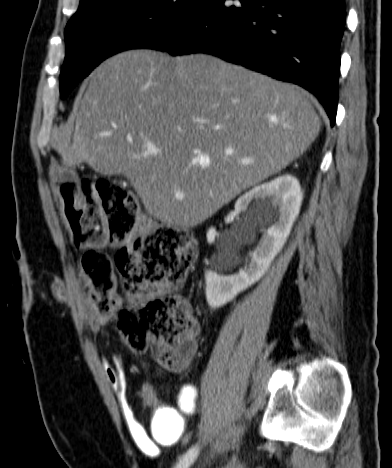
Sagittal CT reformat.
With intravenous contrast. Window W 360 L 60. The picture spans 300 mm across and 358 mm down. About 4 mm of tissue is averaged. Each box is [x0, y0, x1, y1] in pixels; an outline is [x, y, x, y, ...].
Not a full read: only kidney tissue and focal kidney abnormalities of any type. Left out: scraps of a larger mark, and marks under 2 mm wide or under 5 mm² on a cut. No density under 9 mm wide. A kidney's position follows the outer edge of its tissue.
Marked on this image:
The right renal parenchyma is at [204, 170, 304, 310].
The right kidney shows no marked lesion here.